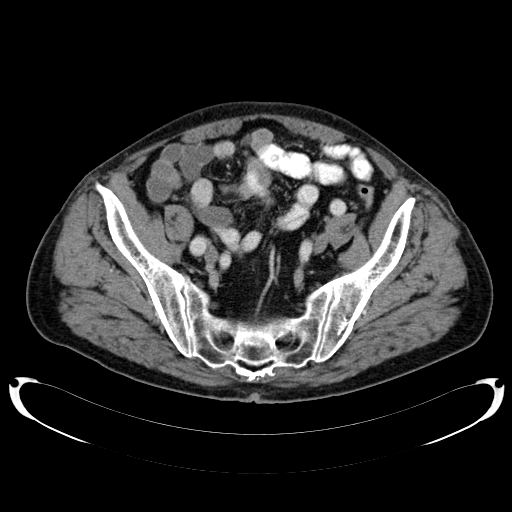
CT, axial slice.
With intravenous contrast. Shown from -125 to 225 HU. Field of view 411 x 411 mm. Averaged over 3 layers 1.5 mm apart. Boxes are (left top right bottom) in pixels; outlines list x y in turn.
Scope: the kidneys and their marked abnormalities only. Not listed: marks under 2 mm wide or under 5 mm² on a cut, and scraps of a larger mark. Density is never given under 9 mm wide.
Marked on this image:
The slice lies below the level of the kidneys, by roughly 8 cm; no kidney tissue is cut.